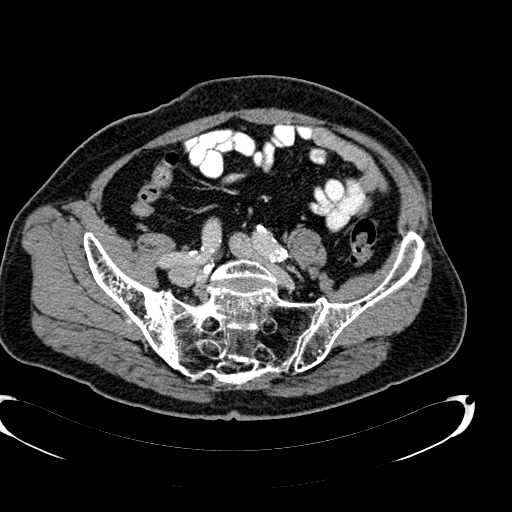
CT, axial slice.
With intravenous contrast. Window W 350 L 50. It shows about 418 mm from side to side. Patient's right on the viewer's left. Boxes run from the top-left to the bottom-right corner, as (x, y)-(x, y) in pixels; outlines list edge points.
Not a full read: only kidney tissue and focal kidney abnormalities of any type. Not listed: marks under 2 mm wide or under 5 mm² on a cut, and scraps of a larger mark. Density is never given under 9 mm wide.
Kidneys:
This slice is roughly 7 cm below the level of the kidneys and shows no kidney.